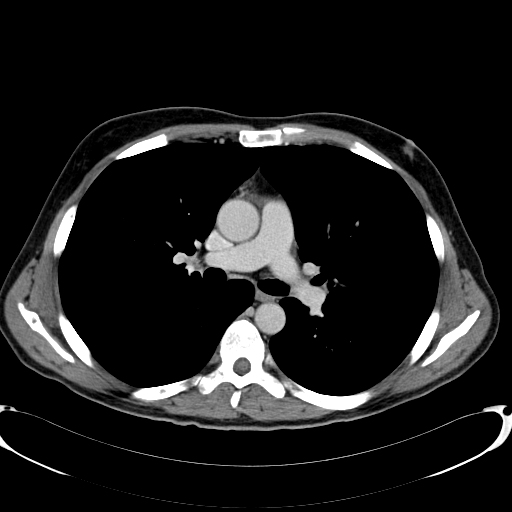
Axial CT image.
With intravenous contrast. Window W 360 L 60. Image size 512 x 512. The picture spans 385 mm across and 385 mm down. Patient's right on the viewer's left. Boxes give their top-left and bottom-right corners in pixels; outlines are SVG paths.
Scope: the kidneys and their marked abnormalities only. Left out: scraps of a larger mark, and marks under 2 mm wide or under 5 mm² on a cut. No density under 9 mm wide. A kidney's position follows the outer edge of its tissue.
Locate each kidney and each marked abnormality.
No kidney is on this slice, which lies about 18 cm above the level of the kidneys.